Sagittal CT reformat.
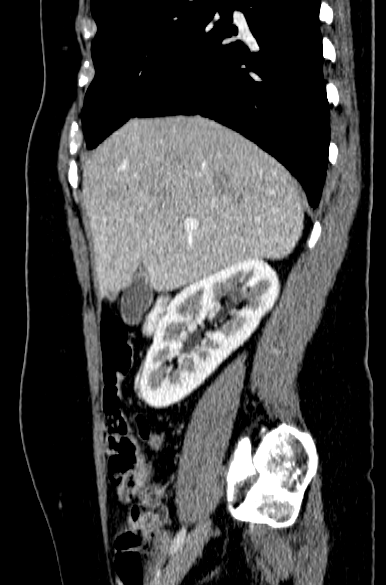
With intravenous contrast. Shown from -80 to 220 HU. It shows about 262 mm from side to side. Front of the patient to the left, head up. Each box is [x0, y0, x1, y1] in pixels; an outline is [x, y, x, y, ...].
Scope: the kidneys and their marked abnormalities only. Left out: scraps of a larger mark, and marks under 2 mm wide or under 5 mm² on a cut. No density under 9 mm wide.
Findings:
The right renal parenchyma is at [138, 256, 281, 408].
The right kidney shows no marked lesion here.